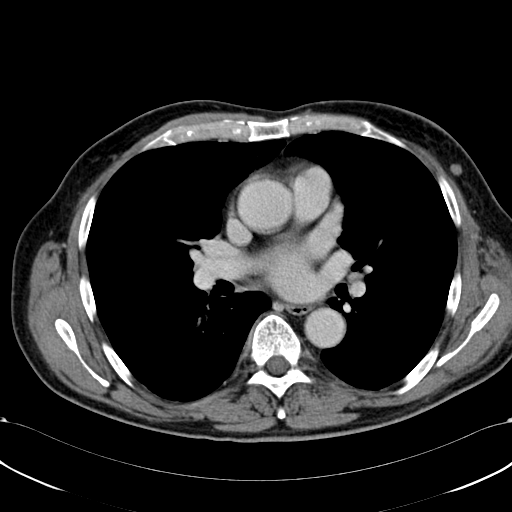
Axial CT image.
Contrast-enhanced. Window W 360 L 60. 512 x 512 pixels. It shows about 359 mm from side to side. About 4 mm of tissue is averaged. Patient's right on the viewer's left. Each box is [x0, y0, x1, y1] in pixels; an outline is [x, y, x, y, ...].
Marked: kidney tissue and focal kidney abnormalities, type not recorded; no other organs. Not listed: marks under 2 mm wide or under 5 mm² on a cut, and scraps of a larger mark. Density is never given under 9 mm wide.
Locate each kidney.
The slice lies above the level of the kidneys, by about 15 cm; no kidney tissue is cut.
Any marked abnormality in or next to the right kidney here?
No.
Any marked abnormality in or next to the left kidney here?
No.